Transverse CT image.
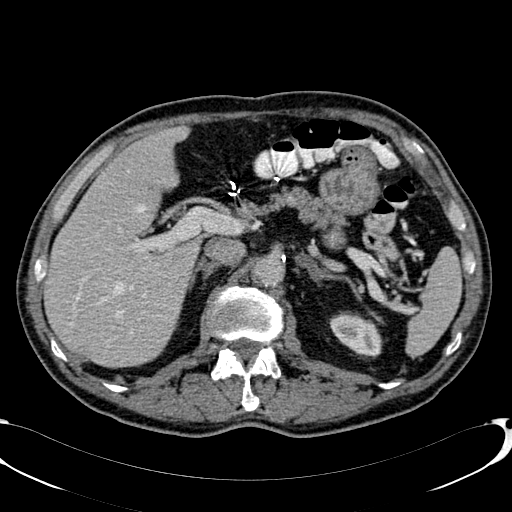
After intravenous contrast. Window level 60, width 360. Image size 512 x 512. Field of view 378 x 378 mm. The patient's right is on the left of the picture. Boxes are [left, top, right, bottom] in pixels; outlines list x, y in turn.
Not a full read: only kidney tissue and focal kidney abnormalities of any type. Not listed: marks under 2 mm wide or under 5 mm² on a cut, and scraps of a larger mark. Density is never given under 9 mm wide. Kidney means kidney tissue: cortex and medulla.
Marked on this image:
The right kidney is not seen on this cut. Left kidney [328, 311, 384, 360], at the level of its upper third.
The left kidney shows no marked abnormality here.